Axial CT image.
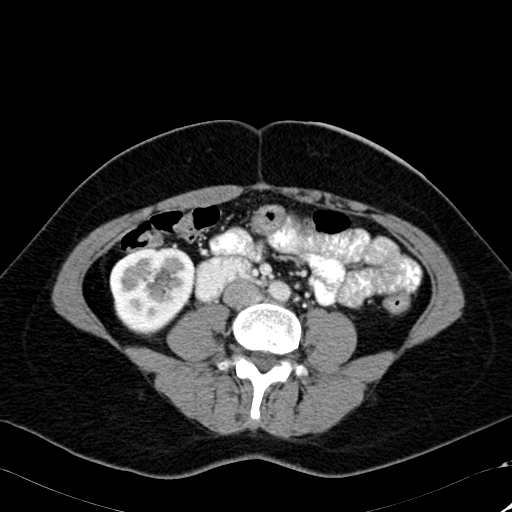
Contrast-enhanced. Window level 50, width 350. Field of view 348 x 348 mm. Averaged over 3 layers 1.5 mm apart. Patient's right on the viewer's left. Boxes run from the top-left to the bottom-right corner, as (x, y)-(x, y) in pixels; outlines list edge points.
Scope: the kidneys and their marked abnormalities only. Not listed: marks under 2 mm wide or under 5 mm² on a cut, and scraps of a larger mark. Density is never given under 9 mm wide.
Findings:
Right kidney (108, 246)-(196, 335), cut through its lower third. The left kidney is not seen on this cut.
No focal abnormality is marked in the right kidney on this image.